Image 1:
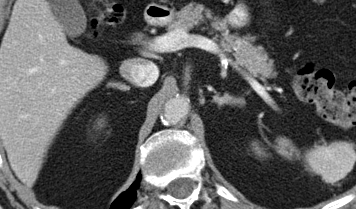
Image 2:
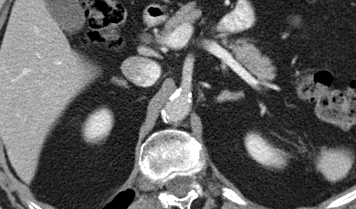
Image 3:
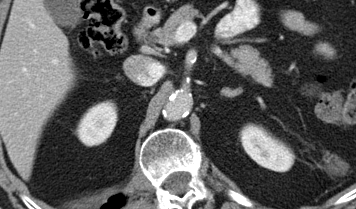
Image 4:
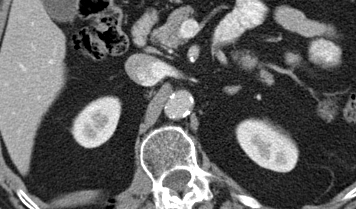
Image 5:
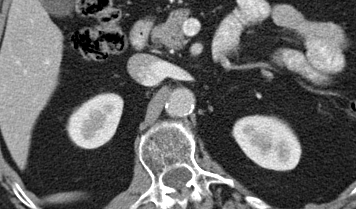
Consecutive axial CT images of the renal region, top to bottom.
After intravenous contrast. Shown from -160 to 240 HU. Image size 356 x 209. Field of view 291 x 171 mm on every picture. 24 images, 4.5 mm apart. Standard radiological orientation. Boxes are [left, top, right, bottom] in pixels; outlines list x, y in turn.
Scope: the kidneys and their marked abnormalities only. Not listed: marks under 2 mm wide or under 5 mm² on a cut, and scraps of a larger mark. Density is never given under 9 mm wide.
Left kidney: first seen on image 1. The right kidney comes into view on image 1. Image 1: right kidney [92, 115, 108, 133] and left kidney [249, 141, 268, 158]. No focal lesion is marked on images 1 to 5.
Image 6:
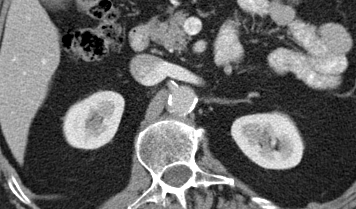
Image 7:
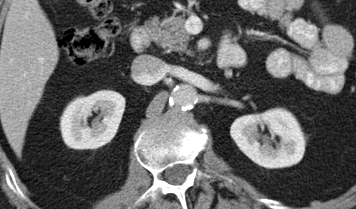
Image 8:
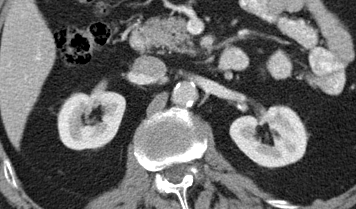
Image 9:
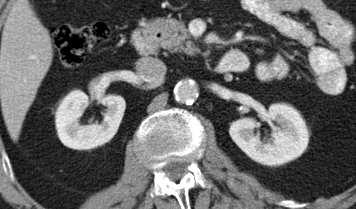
Image 8: right kidney [57, 89, 128, 152] and left kidney [228, 104, 309, 169]. Images 6 to 9: no focal lesion recorded.
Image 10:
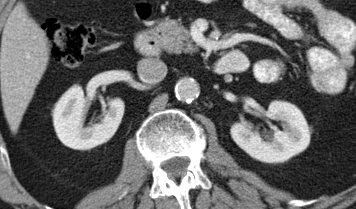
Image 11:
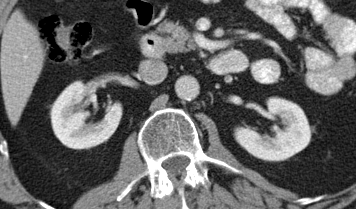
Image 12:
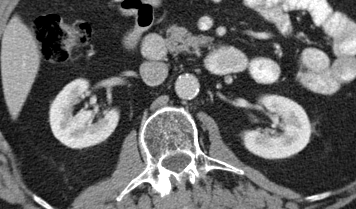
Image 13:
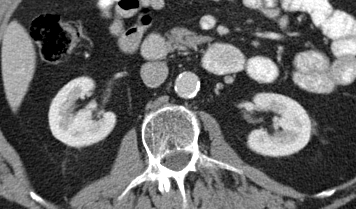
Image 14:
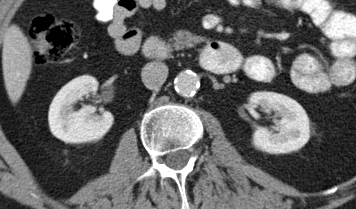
On image 10, right kidney [52, 83, 126, 152] and left kidney [229, 99, 312, 166].
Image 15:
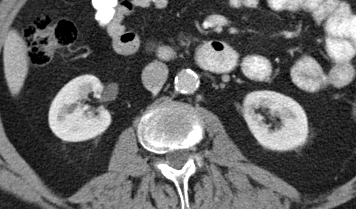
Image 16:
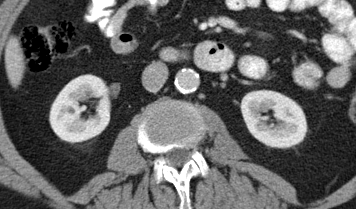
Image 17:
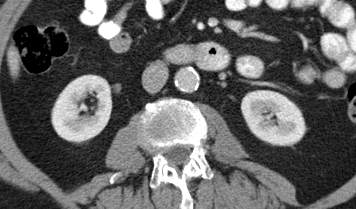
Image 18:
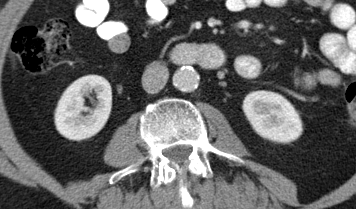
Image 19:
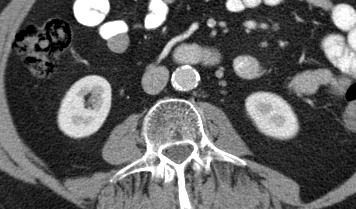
Image 18: right kidney [53, 73, 115, 142] and left kidney [240, 88, 304, 145]. 11 x 6 mm focal lesion of the right kidney, at the junction of the lower pole and interpolar region, seen from image 15 to 16; on image 15 it is at [66, 102, 79, 114].
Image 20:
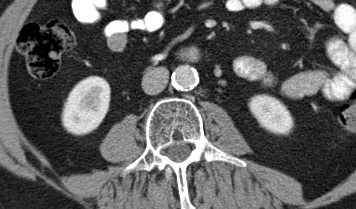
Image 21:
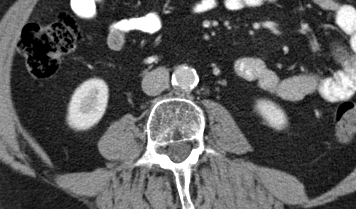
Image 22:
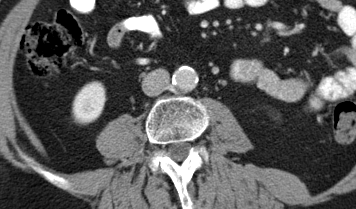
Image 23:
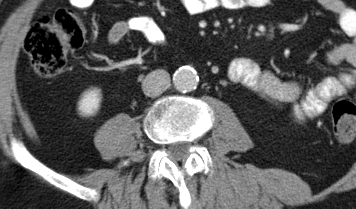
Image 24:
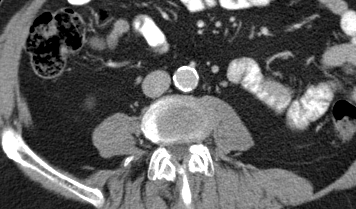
On image 21, right kidney [67, 76, 110, 131] and left kidney [254, 98, 289, 131]. Left kidney: last seen on image 21. The right kidney ends on image 23.
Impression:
Right kidney: about 10.5 cm long, about 140 mL of kidney tissue, one marked focal lesion seen on these images.
The left kidney measures about 10 cm from pole to pole (tissue volume about 140 mL), with no marked focal lesions.